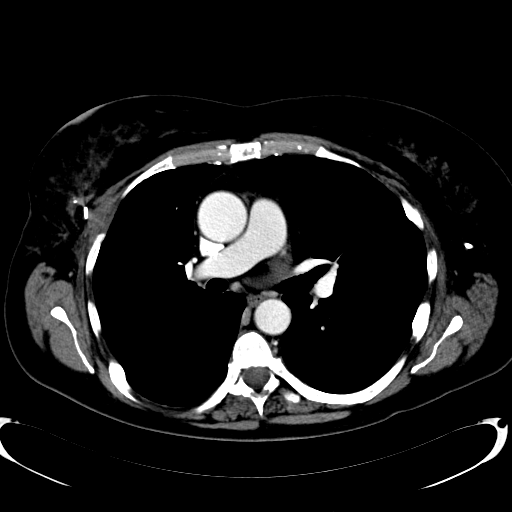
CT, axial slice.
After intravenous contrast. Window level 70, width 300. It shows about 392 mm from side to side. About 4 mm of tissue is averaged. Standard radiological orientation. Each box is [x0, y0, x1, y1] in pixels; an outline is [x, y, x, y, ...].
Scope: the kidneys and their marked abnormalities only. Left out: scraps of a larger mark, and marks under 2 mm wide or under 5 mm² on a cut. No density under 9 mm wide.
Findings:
The slice lies above the level of the kidneys, by roughly 17 cm; no kidney tissue is cut.